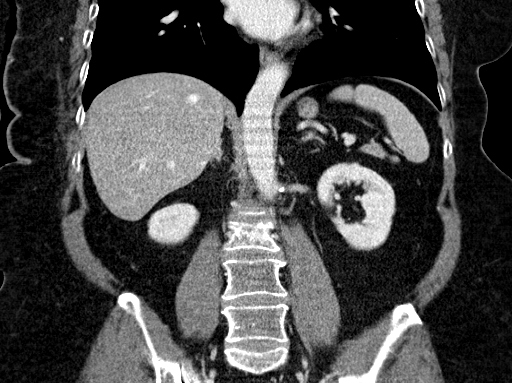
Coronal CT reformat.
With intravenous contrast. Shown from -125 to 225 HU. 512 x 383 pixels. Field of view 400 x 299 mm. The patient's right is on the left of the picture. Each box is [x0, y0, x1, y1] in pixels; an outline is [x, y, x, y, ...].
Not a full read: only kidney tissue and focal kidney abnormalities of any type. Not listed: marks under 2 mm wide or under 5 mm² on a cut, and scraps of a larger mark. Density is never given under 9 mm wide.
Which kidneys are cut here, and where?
Right kidney tissue: [147, 202, 199, 245]. The left renal parenchyma is at [316, 161, 397, 251].
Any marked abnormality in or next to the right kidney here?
No. No focal abnormality is marked in the right kidney on this image.
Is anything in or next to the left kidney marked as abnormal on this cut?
No. No abnormality is recorded in the left kidney on this cut.